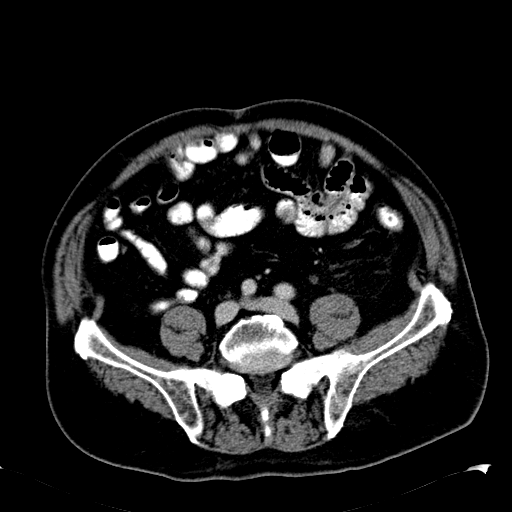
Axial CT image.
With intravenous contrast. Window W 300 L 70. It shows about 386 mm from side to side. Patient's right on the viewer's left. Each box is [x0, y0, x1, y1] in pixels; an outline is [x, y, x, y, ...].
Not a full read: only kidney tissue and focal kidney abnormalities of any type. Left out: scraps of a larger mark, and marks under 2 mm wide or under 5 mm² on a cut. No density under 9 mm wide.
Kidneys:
The slice lies below the level of the kidney, by roughly 3 cm; no kidney tissue is cut.